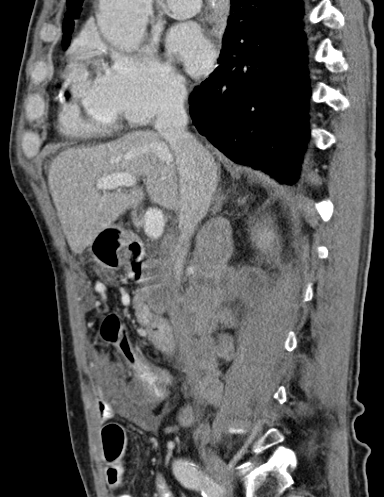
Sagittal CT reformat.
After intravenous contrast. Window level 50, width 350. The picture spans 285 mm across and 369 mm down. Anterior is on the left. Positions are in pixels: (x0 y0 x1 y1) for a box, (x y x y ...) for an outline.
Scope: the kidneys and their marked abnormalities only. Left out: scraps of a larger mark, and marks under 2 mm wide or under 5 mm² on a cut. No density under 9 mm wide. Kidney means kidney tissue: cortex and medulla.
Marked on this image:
Right kidney tissue: outline (248 223 272 223 273 227 278 231 279 238 283 243 282 244 270 243 267 245 270 246 269 249 259 252 258 251 259 244 249 238 249 234 253 229 253 228).
| Finding | Site and notes | Size | Density | Location |
|---|---|---|---|---|
| lesion, right kidney | - | 32 mm | attenuation near 35 HU, close to the kidney tissue beside it (about 35 HU) | (223 261 267 292) |
| lesion, right kidney | - | 11 mm | attenuation near 35 HU | (264 244 281 259) |